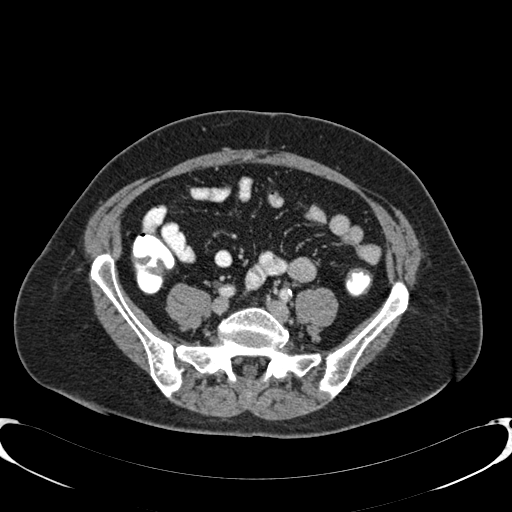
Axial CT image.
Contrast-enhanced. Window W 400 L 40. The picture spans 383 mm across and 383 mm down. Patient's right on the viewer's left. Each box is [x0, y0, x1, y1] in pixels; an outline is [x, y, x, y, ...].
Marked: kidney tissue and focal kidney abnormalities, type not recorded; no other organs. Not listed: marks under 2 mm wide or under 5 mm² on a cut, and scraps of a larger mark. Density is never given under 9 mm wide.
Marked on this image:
This slice is roughly 5 cm below the level of the kidneys and shows no kidney.